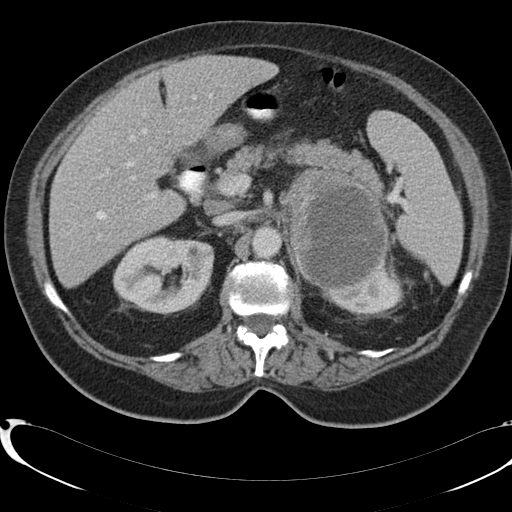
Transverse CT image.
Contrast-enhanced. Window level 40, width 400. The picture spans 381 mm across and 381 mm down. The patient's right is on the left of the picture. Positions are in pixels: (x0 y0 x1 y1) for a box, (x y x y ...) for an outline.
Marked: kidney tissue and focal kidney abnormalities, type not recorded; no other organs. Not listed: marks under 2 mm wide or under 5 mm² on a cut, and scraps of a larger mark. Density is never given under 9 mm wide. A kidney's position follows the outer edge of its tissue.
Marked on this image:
The right renal parenchyma is at (112 235 216 315). Left kidney tissue: outline (371 273 384 273 388 275 392 280 398 282 400 291 402 292 402 298 394 308 385 310 384 312 378 314 356 314 341 308 331 300 331 293 329 292 330 290 338 290 347 287 351 284 354 284 367 278).
| Finding | Site and notes | Size | Density | Location |
|---|---|---|---|---|
| focal abnormality, right kidney | anteromedial part | 0.7 x 0.6 cm | - | (188 244 199 255) |
| mass next to the left kidney | more likely arising from the adrenal gland than from the kidney | 9.1 x 7.5 cm | average density 30 HU, hypodense to the adjacent parenchyma (100 HU) | outline (319 170 333 171 346 176 367 189 377 202 385 230 385 243 380 265 372 271 368 278 339 290 328 290 313 283 300 270 293 253 292 221 294 211 290 203 289 190 294 181 300 175 305 172) |